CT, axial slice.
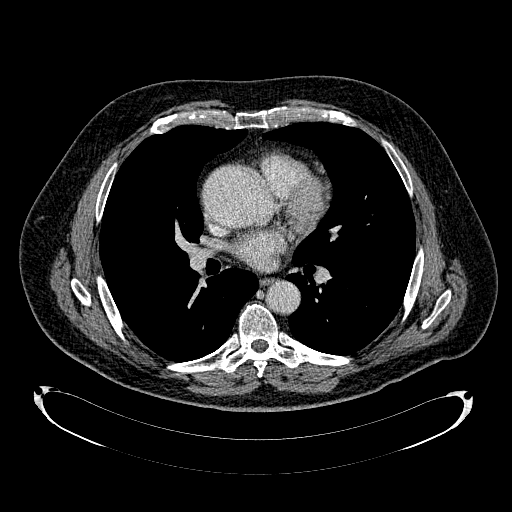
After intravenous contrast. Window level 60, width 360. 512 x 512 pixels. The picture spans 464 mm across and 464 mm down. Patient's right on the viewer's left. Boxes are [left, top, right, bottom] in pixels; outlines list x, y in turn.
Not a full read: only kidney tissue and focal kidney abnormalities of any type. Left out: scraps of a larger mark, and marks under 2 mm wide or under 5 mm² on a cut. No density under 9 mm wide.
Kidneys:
This slice is roughly 14 cm above the level of the kidneys and shows no kidney.